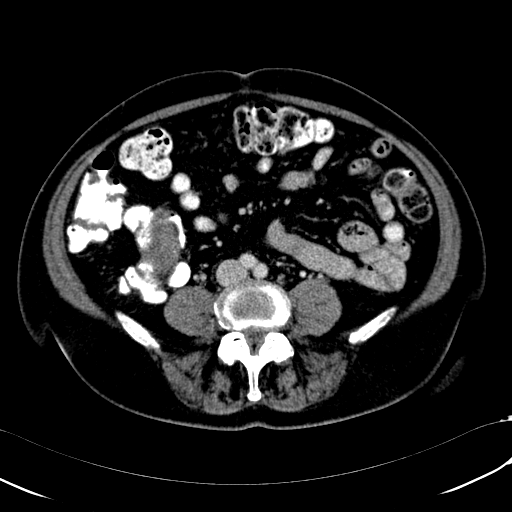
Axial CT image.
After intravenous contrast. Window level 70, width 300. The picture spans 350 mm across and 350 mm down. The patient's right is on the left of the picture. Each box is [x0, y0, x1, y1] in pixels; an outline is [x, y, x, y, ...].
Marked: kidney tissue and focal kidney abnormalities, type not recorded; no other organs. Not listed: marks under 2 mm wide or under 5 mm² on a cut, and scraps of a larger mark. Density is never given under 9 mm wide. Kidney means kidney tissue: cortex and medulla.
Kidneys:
This slice is less than 3 cm below the level of the kidneys and shows no kidney.